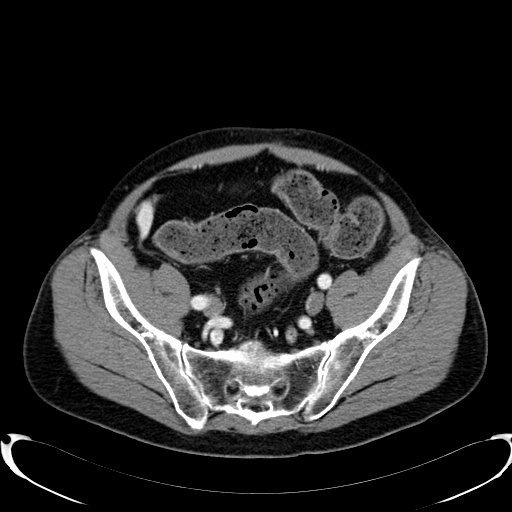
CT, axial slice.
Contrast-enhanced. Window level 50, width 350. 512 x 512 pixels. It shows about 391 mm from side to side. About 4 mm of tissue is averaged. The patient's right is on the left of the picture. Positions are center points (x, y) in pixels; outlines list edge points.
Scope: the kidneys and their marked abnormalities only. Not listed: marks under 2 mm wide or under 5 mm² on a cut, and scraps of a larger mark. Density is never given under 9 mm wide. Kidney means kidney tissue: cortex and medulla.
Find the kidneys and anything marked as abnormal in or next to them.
This slice is roughly 9 cm below the level of the kidney and shows no kidney.